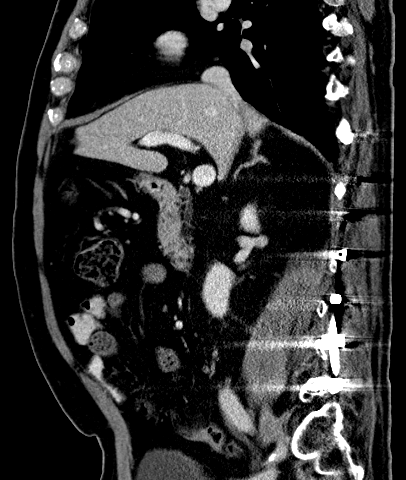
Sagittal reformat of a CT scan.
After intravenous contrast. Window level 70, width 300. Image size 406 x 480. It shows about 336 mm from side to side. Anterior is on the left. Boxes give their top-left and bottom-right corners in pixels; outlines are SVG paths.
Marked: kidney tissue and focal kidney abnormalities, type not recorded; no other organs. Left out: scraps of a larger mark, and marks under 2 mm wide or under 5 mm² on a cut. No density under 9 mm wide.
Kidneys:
Right kidney tissue: in two parts, outline M216 264L224 265L234 275L231 284V289L229 292L227 310L224 314L219 316L211 314L207 310L203 296L204 284L207 276Z and outline M247 205H254L255 206L258 222V231L257 232L248 231L241 223L243 213Z.
No focal abnormality is marked in the right kidney on this image.